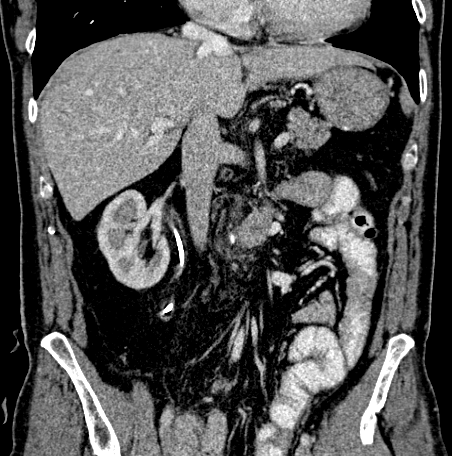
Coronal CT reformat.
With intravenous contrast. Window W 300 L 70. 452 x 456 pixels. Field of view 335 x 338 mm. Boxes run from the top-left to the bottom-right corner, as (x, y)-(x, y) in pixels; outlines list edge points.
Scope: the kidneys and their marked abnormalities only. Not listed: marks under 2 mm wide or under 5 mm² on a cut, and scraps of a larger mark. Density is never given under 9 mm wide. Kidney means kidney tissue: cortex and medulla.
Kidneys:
Right kidney tissue: (96, 188)-(172, 292). No left kidney on this image.